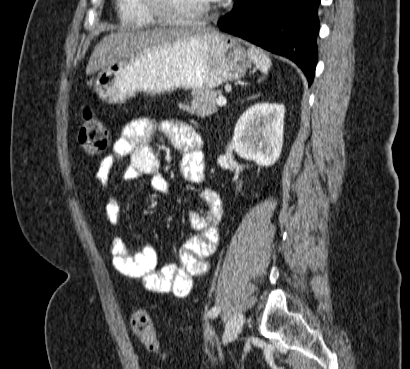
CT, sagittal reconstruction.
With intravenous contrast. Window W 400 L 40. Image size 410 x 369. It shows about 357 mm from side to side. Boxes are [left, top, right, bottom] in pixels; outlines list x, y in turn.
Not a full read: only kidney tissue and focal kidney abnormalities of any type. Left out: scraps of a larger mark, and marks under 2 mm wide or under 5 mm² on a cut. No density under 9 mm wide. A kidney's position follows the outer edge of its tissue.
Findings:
Left kidney tissue: outline [260, 102, 277, 102, 285, 107, 285, 115, 283, 117, 282, 146, 280, 155, 278, 160, 270, 167, 258, 165, 252, 160, 244, 160, 235, 152, 232, 144, 236, 123, 239, 121, 244, 112, 252, 105, 256, 105].
- The left kidney has a focal abnormality of 13 by 7 mm, posterior upper pole, at [267, 109, 279, 125].